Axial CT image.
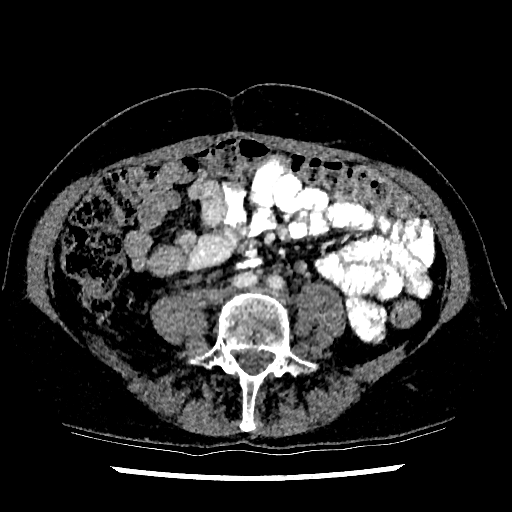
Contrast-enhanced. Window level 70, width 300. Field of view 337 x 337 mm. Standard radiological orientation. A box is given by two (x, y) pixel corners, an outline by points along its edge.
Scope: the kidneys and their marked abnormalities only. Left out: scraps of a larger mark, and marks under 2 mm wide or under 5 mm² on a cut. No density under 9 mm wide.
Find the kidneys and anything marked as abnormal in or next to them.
The slice lies below the level of the kidneys, by less than 3 cm; no kidney tissue is cut.